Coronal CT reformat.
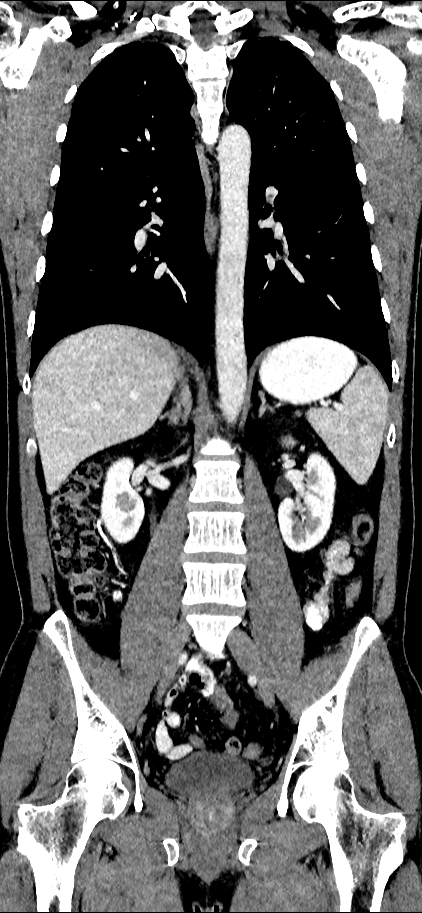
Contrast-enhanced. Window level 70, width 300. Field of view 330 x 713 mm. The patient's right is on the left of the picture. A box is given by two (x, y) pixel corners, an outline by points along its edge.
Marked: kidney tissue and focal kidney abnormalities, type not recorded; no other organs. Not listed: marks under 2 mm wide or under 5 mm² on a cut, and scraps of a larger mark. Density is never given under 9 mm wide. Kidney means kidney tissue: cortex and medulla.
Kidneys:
The right renal parenchyma is at (98, 456)-(147, 545). Left kidney tissue: in two parts, outline (312, 453) (319, 454) (332, 466) (332, 471) (334, 473) (335, 480) (337, 483) (333, 492) (334, 514) (324, 539) (310, 550) (297, 552) (291, 550) (281, 537) (281, 531) (279, 527) (279, 504) (285, 498) (294, 498) (296, 508) (296, 513) (294, 515) (298, 518) (300, 518) (304, 514) (305, 495) (308, 492) (307, 461) (309, 455) and (279, 434)-(296, 449).
No focal lesion is recorded in either kidney on this cut.